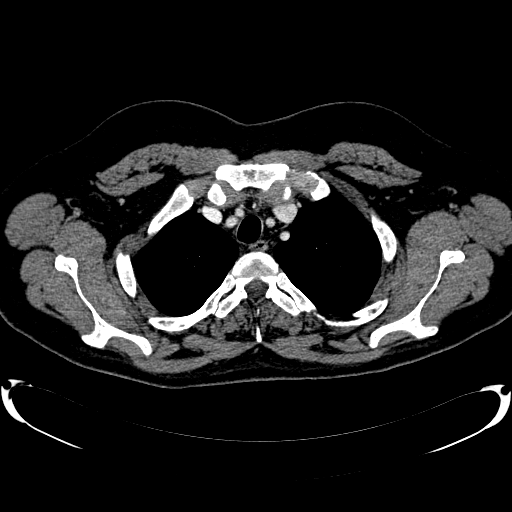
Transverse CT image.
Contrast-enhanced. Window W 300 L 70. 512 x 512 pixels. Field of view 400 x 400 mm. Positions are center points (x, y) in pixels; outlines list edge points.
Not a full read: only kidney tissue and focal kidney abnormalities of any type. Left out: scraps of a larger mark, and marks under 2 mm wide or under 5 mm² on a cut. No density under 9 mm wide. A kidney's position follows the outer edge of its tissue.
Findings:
The slice lies above the level of the kidneys, by roughly 24 cm; no kidney tissue is cut.